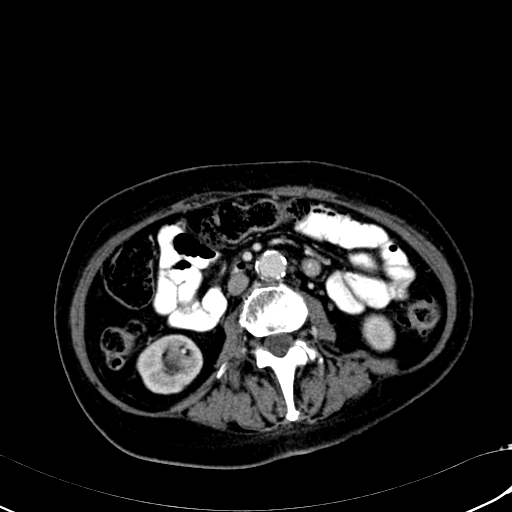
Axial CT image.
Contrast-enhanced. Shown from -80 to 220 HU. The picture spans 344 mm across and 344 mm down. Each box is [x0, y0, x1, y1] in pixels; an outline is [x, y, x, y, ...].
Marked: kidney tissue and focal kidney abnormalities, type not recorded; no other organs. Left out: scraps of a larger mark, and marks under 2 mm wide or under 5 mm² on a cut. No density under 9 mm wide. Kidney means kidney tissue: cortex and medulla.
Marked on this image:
Right kidney [136, 333, 205, 396]; the slice crosses its lower third. Left kidney [361, 312, 396, 352], cut through its lower third.
Lesion of the right kidney, at [166, 364, 179, 376]; only its edge is cut here.